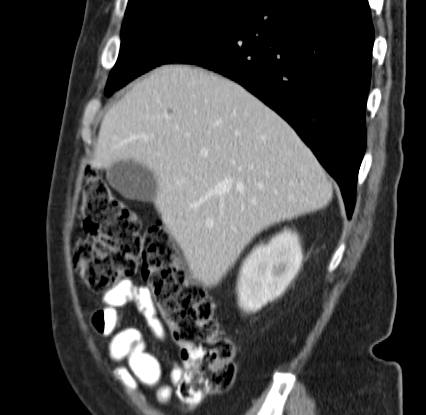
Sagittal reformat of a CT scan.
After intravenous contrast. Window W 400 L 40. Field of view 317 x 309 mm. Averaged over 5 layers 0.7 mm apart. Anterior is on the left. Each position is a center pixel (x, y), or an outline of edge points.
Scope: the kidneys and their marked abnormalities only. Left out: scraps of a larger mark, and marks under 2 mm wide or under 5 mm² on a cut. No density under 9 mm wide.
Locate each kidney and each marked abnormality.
Right kidney tissue: outline (285, 230) (295, 232) (299, 237) (303, 258) (298, 273) (280, 297) (267, 303) (260, 310) (250, 312) (242, 310) (238, 302) (237, 288) (241, 267) (245, 259) (255, 247) (260, 244) (264, 244) (272, 237).
No focal abnormality is marked in the right kidney on this image.